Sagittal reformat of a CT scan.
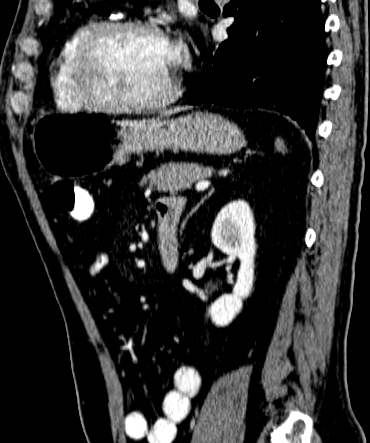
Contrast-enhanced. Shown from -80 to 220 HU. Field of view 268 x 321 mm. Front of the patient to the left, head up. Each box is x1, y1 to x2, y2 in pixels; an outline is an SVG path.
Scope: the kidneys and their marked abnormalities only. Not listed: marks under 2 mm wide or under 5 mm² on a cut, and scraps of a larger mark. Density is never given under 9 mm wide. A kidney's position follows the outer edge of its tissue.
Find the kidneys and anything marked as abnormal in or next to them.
Left kidney tissue: outline M238 199H242L248 203L252 209L253 218L255 220V279L253 281L252 292L245 299L244 304L238 315L229 325L219 327L217 325H214L210 320L208 315L209 305L223 294H226L233 290L235 280L238 274V269L241 264L238 261L237 257H227L216 248L212 242L211 233L213 224L219 212L227 203H231Z.
The left kidney shows no marked focal abnormality here.